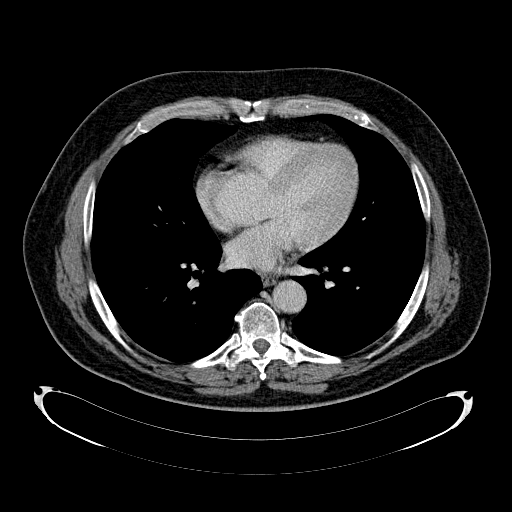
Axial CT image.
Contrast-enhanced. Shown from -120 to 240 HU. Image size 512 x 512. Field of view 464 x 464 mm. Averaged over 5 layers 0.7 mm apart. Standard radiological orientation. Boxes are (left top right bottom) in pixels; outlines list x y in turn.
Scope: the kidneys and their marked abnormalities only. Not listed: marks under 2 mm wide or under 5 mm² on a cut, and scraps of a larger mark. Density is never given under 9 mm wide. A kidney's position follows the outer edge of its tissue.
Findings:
No kidney is on this slice, which lies about 12 cm above the level of the kidneys.